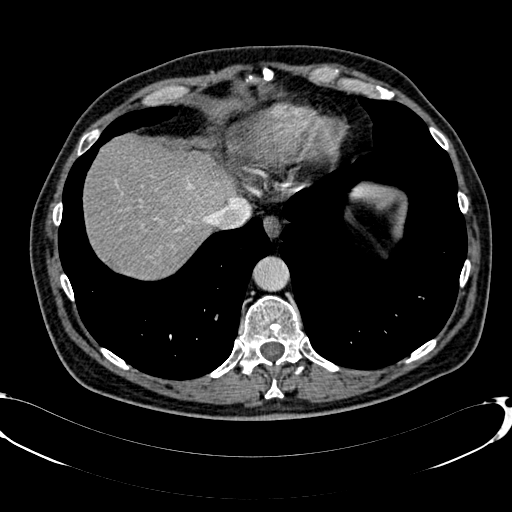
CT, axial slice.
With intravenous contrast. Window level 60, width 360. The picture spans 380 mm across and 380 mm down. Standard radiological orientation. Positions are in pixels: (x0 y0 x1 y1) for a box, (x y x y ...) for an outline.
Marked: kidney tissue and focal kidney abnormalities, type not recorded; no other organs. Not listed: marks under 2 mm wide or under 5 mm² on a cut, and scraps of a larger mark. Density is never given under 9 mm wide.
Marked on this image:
No kidney is on this slice, which lies less than 3 cm above the level of the kidneys.